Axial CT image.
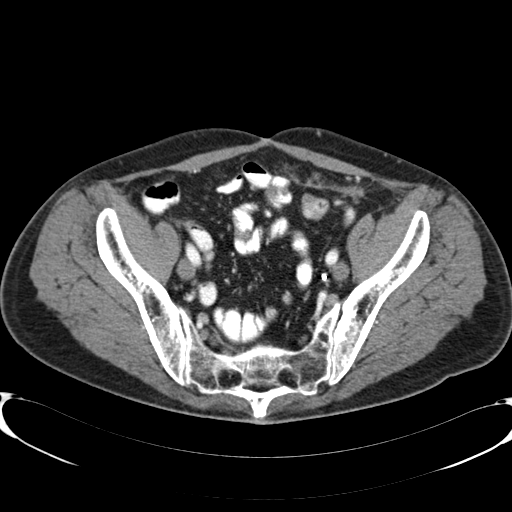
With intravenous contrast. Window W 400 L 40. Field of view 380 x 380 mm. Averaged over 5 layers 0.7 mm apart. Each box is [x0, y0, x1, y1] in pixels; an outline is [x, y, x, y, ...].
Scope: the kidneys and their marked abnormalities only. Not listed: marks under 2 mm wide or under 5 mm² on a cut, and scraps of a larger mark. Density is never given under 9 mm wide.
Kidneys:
This slice is roughly 13 cm below the level of the kidneys and shows no kidney.